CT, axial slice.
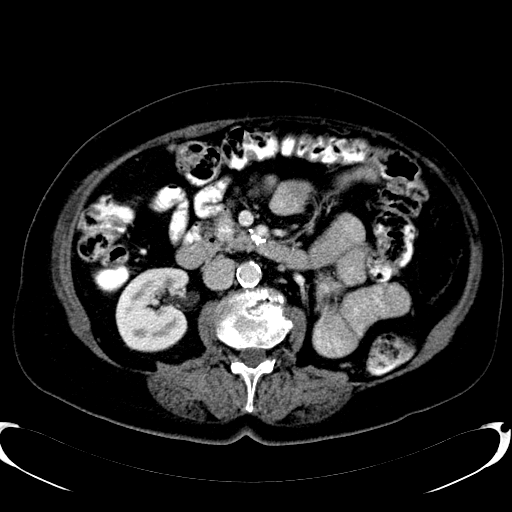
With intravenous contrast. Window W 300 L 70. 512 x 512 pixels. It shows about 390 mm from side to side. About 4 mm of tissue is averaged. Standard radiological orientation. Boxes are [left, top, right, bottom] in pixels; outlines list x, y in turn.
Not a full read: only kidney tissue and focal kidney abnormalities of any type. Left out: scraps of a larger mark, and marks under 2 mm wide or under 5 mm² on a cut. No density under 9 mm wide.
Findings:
Right kidney [114, 266, 190, 354], cut through its interpolar region. The left renal fossa holds no kidney.